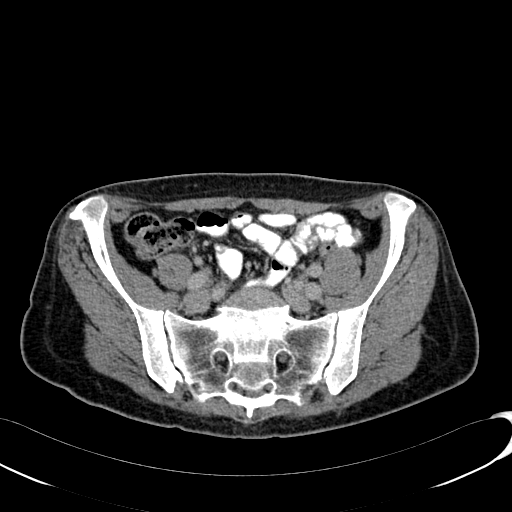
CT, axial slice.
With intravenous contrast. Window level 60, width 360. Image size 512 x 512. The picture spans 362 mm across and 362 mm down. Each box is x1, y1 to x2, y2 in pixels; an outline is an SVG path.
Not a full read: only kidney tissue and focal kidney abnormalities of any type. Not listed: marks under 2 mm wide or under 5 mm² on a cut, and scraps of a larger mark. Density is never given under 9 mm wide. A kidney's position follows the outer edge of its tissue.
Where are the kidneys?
The slice lies below the level of the kidneys, by roughly 9 cm; no kidney tissue is cut.
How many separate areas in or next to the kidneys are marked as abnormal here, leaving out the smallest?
None.